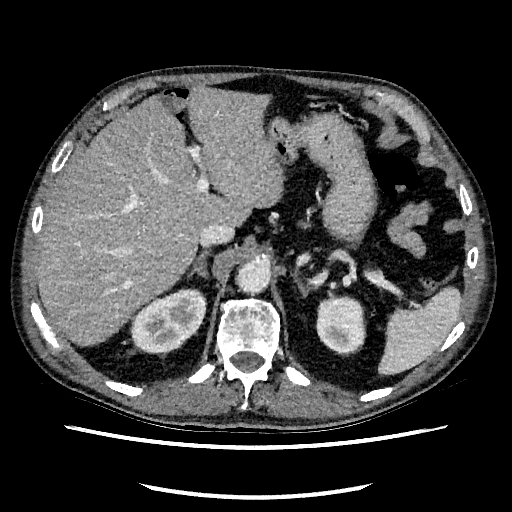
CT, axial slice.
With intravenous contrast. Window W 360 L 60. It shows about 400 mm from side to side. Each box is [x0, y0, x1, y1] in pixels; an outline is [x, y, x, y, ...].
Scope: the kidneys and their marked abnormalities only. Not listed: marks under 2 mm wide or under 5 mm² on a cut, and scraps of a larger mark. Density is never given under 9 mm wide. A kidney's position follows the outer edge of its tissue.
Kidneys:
Right kidney tissue: outline [184, 289, 197, 291, 201, 293, 201, 295, 205, 298, 206, 308, 204, 319, 202, 320, 202, 323, 198, 327, 196, 332, 190, 335, 178, 348, 171, 349, 170, 351, 167, 351, 165, 353, 151, 353, 145, 351, 144, 349, 138, 349, 133, 342, 131, 333, 134, 317, 142, 308, 149, 305, 150, 303, 160, 300, 161, 298, 164, 298, 166, 296, 169, 296, 170, 294, 183, 291]; the slice crosses its upper pole. Left kidney tissue: outline [335, 297, 353, 298, 354, 300, 360, 302, 361, 305, 364, 307, 366, 320, 366, 338, 361, 348, 359, 348, 355, 352, 335, 352, 326, 346, 320, 339, 319, 335, 317, 334, 317, 307, 319, 306, 321, 301], at the level of its upper pole.
No focal abnormality is recorded in either kidney on this cut.